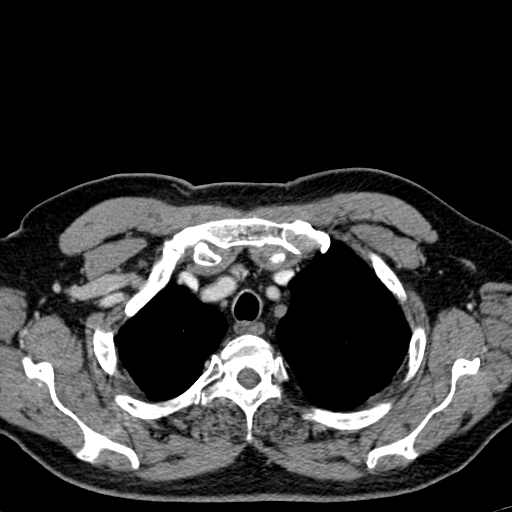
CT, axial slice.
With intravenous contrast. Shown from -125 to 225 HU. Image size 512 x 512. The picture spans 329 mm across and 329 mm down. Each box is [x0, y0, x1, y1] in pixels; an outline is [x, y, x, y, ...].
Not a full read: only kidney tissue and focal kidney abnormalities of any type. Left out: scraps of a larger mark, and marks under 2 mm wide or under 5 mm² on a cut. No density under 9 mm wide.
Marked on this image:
No kidney is on this slice, which lies roughly 20 cm above the level of the kidneys.